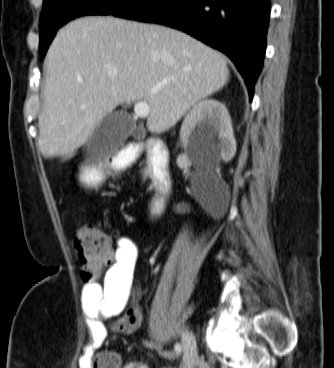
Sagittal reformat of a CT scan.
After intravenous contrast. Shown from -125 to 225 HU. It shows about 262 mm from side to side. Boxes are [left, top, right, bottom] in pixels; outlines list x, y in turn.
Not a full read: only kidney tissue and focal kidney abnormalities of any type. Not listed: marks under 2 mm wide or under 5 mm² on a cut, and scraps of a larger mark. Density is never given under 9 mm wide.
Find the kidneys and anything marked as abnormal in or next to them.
Right kidney tissue: [179, 97, 238, 163].
No focal abnormality is marked in the right kidney on this image.